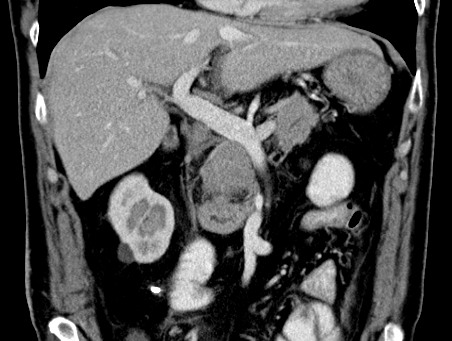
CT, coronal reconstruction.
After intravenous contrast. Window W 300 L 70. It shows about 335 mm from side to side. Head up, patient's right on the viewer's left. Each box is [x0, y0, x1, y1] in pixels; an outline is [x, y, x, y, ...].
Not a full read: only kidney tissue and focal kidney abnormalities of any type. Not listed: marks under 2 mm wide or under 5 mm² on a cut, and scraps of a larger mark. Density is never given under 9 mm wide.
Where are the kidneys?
Right kidney tissue: outline [132, 174, 140, 174, 144, 176, 152, 189, 161, 196, 165, 197, 170, 202, 174, 211, 175, 224, 168, 247, 164, 254, 153, 263, 139, 263, 135, 261, 134, 253, 128, 244, 123, 243, 121, 241, 120, 237, 116, 233, 111, 224, 108, 216, 111, 196, 115, 188, 124, 178]. No left kidney on this image.
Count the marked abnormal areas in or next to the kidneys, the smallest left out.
Two.
- 17 mm abnormality of the right kidney, lateral lower pole, at [115, 242, 136, 266]; mean about 10 HU, close to water in density.
- Right renal abnormality, at [120, 201, 127, 206]; only its edge is cut here.